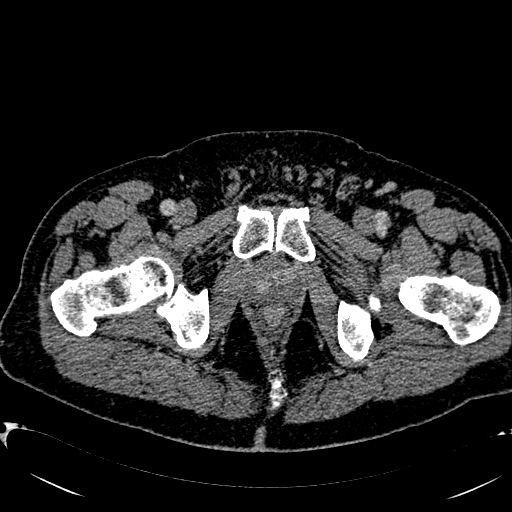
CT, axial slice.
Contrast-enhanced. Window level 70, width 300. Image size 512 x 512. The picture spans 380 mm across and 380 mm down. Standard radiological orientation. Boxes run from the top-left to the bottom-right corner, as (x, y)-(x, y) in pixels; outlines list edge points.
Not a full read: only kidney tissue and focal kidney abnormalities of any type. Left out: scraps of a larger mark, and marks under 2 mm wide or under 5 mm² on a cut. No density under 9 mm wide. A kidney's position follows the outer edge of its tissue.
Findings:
This slice is roughly 21 cm below the level of the kidney and shows no kidney.